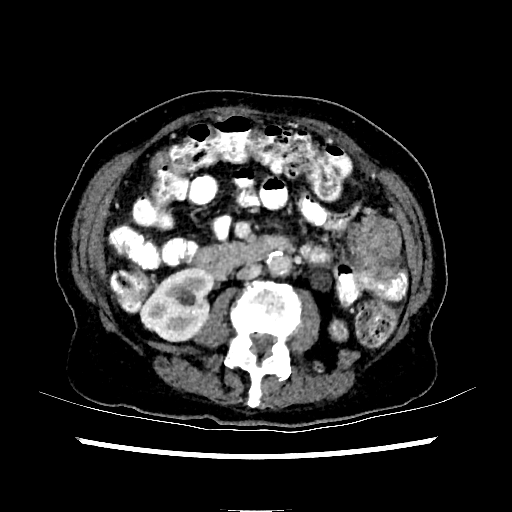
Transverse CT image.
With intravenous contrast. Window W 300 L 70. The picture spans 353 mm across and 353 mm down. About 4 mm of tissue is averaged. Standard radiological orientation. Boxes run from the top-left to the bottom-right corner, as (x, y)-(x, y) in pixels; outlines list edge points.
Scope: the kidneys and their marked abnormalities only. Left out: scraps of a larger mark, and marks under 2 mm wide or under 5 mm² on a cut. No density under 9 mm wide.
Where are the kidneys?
Right kidney tissue: outline (185, 269) (201, 269) (213, 279) (210, 292) (209, 291) (203, 297) (209, 304) (209, 314) (203, 327) (190, 338) (186, 340) (167, 340) (159, 336) (155, 331) (148, 329) (141, 321) (140, 312) (145, 302) (148, 300) (152, 293) (158, 289) (165, 280) (175, 275) (179, 271). Left kidney tissue: outline (334, 321) (339, 321) (345, 325) (347, 336) (344, 340) (339, 340) (333, 337) (331, 333) (331, 324); the slice crosses its lower pole.
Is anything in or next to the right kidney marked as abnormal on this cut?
No. No abnormality is recorded in the right kidney on this cut.
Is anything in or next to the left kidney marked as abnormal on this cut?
No. No abnormality is recorded in the left kidney on this cut.